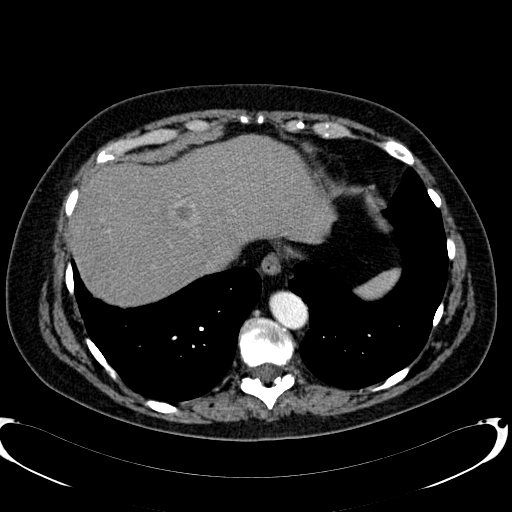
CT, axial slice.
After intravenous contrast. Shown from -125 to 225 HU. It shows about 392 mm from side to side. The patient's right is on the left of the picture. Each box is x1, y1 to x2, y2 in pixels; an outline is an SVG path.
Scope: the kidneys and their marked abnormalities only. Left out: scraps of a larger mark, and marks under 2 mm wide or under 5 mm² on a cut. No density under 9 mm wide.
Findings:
No kidney is on this slice, which lies about 7 cm above the level of the kidneys.